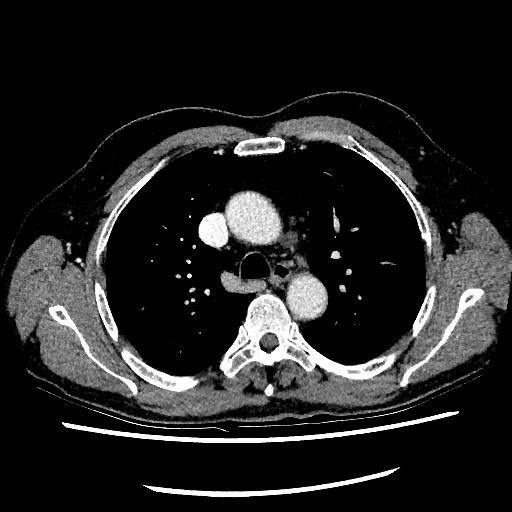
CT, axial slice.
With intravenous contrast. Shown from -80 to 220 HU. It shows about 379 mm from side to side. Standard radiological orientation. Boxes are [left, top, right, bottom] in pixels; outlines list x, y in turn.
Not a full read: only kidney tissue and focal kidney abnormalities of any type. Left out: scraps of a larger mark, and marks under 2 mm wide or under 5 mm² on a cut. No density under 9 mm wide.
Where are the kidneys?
No kidney is on this slice, which lies roughly 20 cm above the level of the kidneys.
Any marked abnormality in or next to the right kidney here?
No.
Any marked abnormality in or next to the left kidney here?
No.